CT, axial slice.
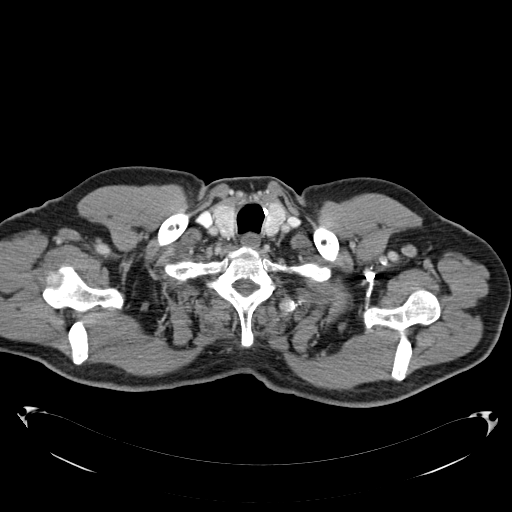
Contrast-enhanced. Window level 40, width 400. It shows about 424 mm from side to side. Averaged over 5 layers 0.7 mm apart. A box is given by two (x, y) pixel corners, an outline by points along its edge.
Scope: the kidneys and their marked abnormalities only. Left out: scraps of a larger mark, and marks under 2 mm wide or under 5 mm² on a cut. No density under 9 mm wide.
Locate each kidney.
No kidney is on this slice, which lies roughly 28 cm above the level of the kidney.
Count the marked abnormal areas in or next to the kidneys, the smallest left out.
None.